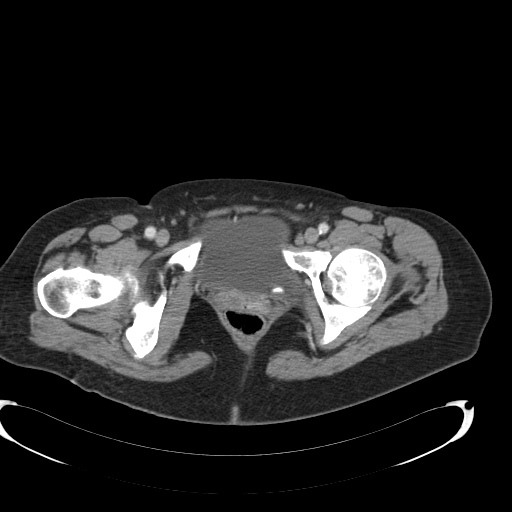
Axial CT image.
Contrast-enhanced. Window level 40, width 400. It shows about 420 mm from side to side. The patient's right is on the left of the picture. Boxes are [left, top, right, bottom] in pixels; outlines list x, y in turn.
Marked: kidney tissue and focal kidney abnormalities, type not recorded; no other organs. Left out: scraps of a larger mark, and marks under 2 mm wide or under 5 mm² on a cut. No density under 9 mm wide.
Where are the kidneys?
The slice lies below the level of the kidneys, by roughly 20 cm; no kidney tissue is cut.
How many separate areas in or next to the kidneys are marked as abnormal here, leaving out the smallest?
None.